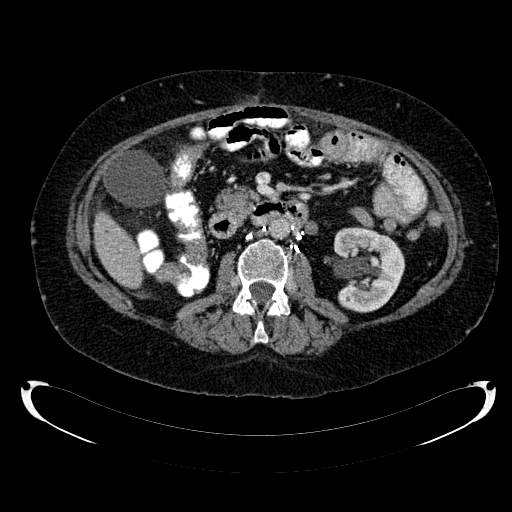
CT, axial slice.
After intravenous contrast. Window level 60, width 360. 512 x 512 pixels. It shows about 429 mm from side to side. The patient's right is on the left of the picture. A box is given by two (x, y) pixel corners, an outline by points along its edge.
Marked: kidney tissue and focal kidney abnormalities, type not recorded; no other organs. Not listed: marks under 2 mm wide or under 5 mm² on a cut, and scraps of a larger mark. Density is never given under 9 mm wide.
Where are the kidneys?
The right kidney is absent. Left kidney tissue: outline (346, 228) (370, 229) (374, 230) (375, 232) (381, 235) (388, 236) (400, 248) (403, 257) (405, 258) (405, 271) (403, 272) (402, 278) (399, 285) (397, 286) (394, 295) (389, 299) (389, 301) (384, 306) (376, 310) (356, 311) (348, 309) (341, 306) (338, 300) (339, 291) (347, 284) (357, 286) (360, 290) (368, 290) (380, 275) (383, 263) (382, 256) (379, 253) (369, 251) (368, 249) (360, 247) (354, 250) (352, 254) (349, 254) (347, 257) (343, 257) (342, 255) (339, 255) (335, 252) (335, 236) (340, 230).
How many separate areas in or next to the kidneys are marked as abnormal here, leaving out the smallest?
Two.
- Marked area at the sinus of the left kidney, at (329, 257)-(377, 280); possibly part of the collecting system rather than a lesion; mean about 10 HU, darker than the nearby kidney tissue (about 125 HU).
- Left renal lesion, at (345, 295)-(351, 303); smaller than 5 mm in this plane.